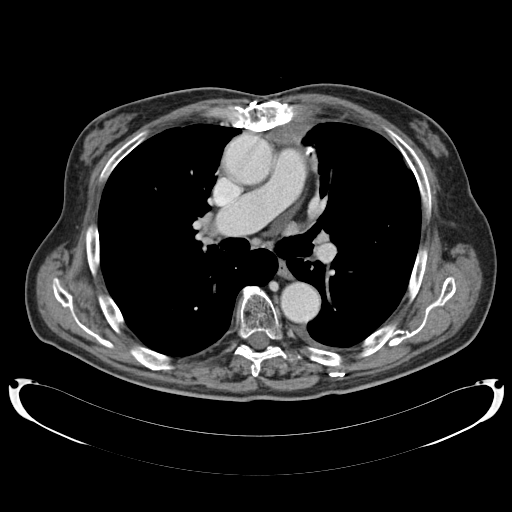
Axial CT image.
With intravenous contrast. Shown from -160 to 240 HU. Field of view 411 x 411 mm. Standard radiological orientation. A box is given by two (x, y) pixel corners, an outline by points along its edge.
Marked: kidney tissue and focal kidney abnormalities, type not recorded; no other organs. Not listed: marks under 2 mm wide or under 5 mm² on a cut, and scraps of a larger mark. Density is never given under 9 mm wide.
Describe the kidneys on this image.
No kidney is on this slice, which lies roughly 15 cm above the level of the kidneys.